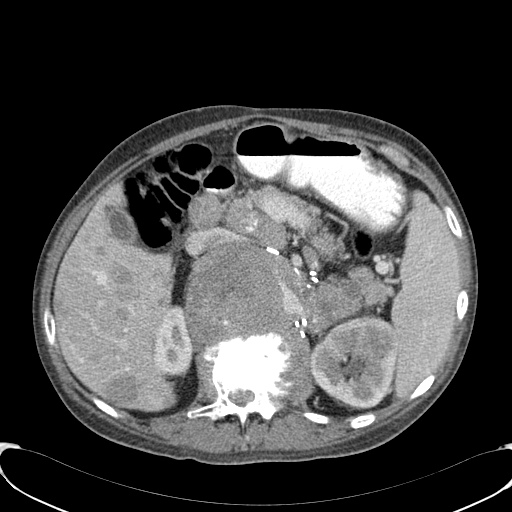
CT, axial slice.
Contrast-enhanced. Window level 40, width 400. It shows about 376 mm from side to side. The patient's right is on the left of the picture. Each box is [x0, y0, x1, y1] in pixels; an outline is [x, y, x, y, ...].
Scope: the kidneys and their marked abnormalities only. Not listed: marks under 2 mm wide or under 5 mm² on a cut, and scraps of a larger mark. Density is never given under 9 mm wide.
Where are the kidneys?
Right kidney tissue: outline [174, 307, 181, 307, 184, 312, 187, 330, 192, 340, 192, 356, 190, 364, 184, 372, 178, 374, 168, 374, 156, 368, 154, 364, 154, 355, 158, 331, 161, 323, 166, 313]; the slice crosses its upper pole. Left kidney tissue: outline [357, 320, 383, 321, 394, 330, 398, 338, 394, 372, 391, 383, 382, 400, 376, 405, 370, 407, 357, 407, 326, 391, 319, 384, 311, 368, 311, 356, 313, 350, 315, 352, 317, 347, 325, 341, 333, 330].
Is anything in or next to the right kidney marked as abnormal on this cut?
No. No lesion is recorded in the right kidney on this cut.
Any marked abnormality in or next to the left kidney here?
No. No focal abnormality is marked in the left kidney on this image.